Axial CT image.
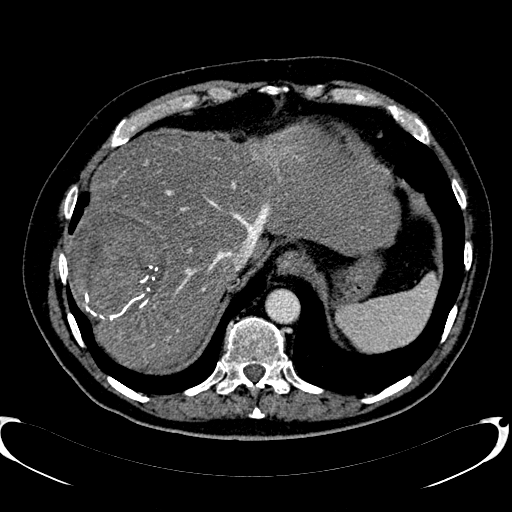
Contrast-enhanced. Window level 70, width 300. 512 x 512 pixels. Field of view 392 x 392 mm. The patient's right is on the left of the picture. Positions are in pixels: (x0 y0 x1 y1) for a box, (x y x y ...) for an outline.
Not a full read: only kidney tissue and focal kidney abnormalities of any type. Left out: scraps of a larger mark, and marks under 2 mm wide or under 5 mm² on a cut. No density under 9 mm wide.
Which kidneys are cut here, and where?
No kidney is on this slice, which lies about 4 cm above the level of the kidneys.
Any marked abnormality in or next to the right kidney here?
No.
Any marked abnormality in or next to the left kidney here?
No.